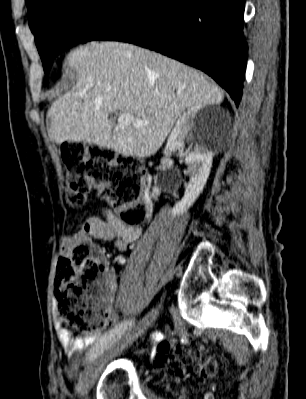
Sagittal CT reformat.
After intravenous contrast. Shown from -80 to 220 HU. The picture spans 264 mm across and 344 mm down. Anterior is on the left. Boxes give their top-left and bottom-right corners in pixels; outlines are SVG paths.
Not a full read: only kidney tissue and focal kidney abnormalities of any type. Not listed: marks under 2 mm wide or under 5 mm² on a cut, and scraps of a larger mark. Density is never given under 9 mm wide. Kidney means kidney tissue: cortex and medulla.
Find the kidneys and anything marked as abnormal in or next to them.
Right kidney tissue: outline M196 104L205 105L198 111L192 124L190 125L191 138L201 148H206L217 152L213 158L208 181L202 189V191L199 193L198 197L187 211L183 213H175L174 207L177 202H179L182 199L185 192V188L190 178L188 174V168L185 163L188 146L186 143H185L183 150L181 152H175L172 155H166L164 153V148L167 145L168 137L173 127L182 113L187 108H190Z.
The right kidney has a focal abnormality of 42 x 38 mm, posterior upper pole, outline M208 104H217L223 108H226L229 110V114L233 119L234 130L231 132L233 134V139L230 140L232 144L229 146V148L218 152L207 150L205 148H199V146L194 143L191 139L190 124L197 111Z; mean about 5 HU, near water density, hypodense to the adjacent parenchyma (85 HU).